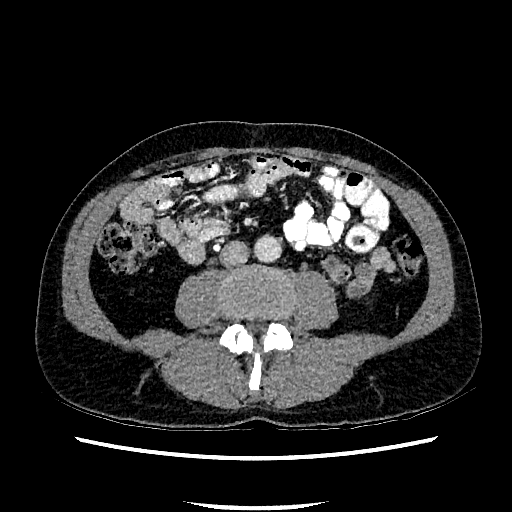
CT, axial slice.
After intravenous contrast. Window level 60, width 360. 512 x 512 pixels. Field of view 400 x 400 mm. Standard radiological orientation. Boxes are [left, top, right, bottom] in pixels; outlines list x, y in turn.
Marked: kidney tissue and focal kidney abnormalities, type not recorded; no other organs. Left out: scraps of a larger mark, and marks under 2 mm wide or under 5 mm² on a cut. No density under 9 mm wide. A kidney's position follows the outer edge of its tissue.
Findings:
No kidney is on this slice, which lies less than 3 cm below the level of the kidneys.